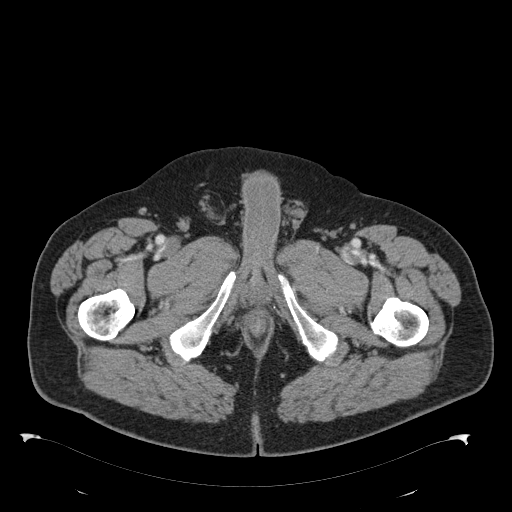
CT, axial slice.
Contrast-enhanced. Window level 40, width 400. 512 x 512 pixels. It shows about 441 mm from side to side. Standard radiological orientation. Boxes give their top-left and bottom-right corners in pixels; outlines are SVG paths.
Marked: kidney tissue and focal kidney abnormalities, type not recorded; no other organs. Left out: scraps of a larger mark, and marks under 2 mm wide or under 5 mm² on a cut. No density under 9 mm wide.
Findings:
No kidney is on this slice, which lies about 24 cm below the level of the kidneys.